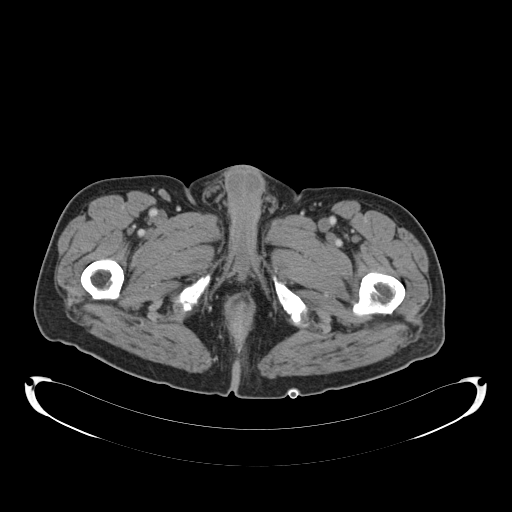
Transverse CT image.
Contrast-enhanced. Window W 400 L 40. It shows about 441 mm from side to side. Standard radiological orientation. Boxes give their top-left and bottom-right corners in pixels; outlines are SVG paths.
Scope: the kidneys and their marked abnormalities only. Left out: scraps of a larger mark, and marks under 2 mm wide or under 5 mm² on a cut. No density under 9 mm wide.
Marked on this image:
No kidney is on this slice, which lies about 18 cm below the level of the kidneys.